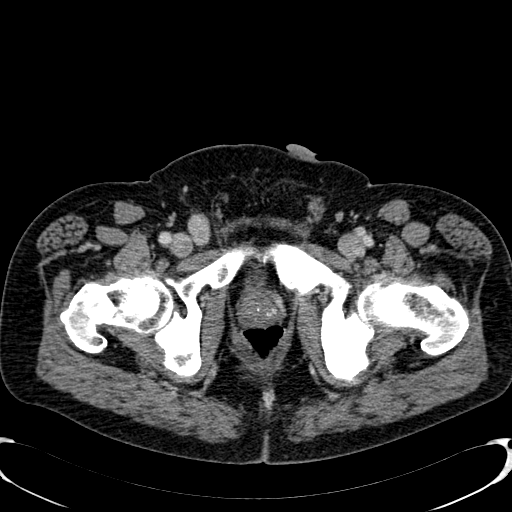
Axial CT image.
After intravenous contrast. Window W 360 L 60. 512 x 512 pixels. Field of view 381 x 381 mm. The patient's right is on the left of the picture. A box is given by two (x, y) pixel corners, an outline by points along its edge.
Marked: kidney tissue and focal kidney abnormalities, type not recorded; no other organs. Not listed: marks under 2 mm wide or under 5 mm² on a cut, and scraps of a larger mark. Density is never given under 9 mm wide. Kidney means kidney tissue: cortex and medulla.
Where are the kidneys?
This slice is roughly 19 cm below the level of the kidneys and shows no kidney.
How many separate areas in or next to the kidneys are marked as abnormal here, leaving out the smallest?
None.